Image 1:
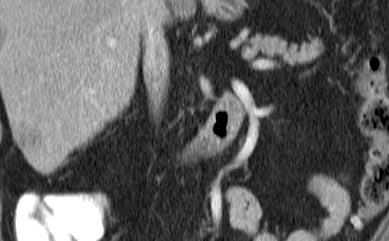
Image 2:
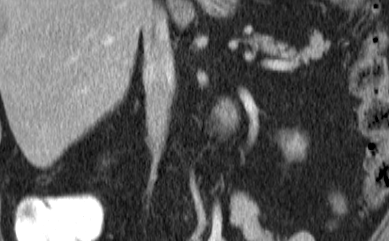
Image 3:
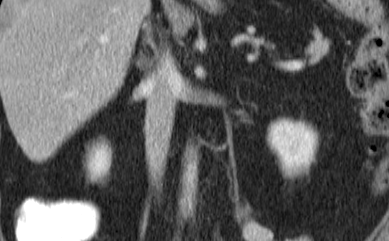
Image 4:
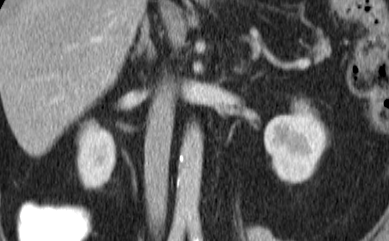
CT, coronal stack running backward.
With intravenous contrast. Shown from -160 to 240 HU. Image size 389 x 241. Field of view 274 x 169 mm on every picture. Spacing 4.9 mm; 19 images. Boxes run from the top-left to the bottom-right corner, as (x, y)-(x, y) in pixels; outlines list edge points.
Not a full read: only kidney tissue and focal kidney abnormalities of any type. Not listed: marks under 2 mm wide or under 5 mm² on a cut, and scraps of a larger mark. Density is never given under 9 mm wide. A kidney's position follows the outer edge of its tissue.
The left kidney comes into view on image 2. The right kidney comes into view on image 3. Image 4: right kidney (76, 122)-(117, 192) and left kidney (262, 101)-(329, 186).
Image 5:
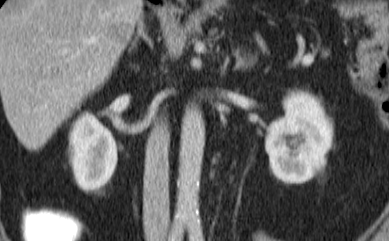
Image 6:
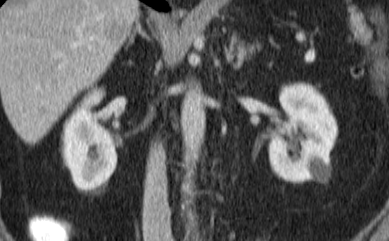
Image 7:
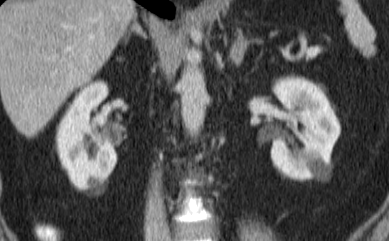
On image 5, right kidney (67, 111)-(119, 195) and left kidney (263, 88)-(335, 186). The right kidney shows an abnormality that goes on past image 7. The left kidney shows an abnormality that goes on past image 7.
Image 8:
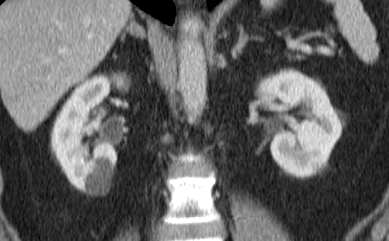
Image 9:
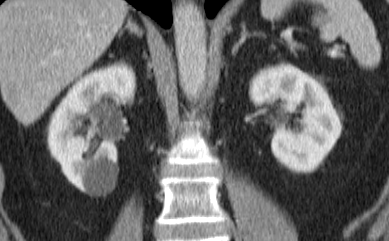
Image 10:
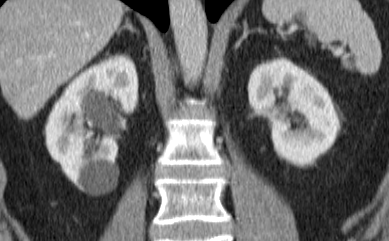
Image 10: left kidney (246, 56)-(342, 168). The left kidney has an abnormality of 22 by 14 mm, lateral lower pole, seen from image 5 to 8; on image 7 it is at (305, 155)-(334, 182); average density 15 HU, lower than the kidney tissue beside it (about 130 HU). The right kidney shows an abnormality that goes on past image 10.
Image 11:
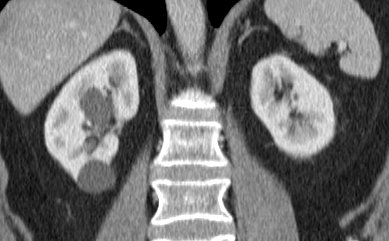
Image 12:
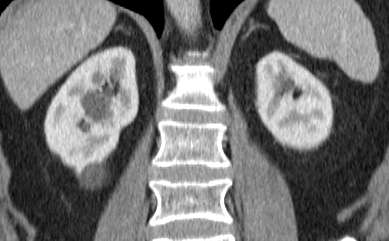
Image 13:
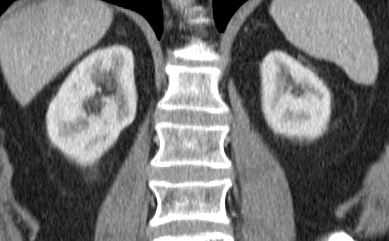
On image 12, right kidney outline (113, 47) (126, 47) (135, 56) (136, 80) (139, 92) (139, 107) (135, 119) (130, 124) (120, 130) (118, 141) (115, 148) (103, 163) (90, 163) (84, 168) (81, 174) (78, 175) (49, 147) (45, 134) (46, 116) (48, 114) (48, 110) (52, 101) (72, 73) (85, 60) (91, 56) (97, 54) (100, 51) and left kidney (254, 49)-(335, 151). 31 by 28 mm abnormality of the right kidney, posterior lower pole, seen from image 7 to 13; on image 10 it is at (77, 157)-(121, 197); average density 10 HU, lower than the kidney tissue beside it (about 150 HU).
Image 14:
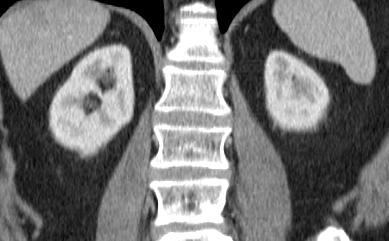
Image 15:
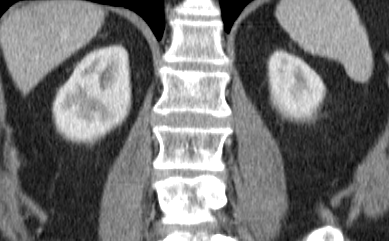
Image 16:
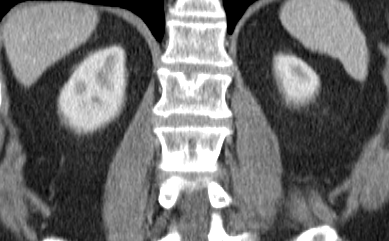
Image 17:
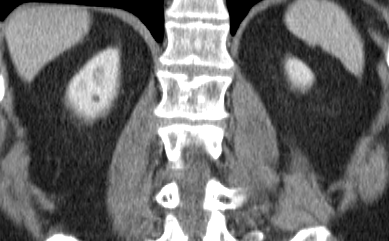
Image 14: right kidney (48, 43)-(136, 158) and left kidney (263, 47)-(332, 132). 6 by 5 mm abnormality of the right kidney, posterior part, at the junction of the interpolar region and upper pole, on images 16 to 17, widest on image 17 at (91, 93)-(101, 103). Left kidney: last seen on image 17.
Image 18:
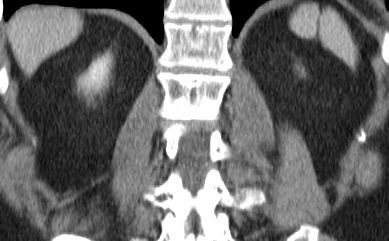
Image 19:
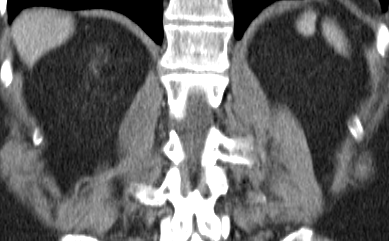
Image 18: right kidney (78, 53)-(112, 94). Right kidney: last seen on image 18.
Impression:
Right kidney: about 12 cm long, about 160 mL of kidney tissue, two marked abnormalities.
The left kidney measures about 11 cm from pole to pole (tissue volume about 150 mL), with one marked abnormality.